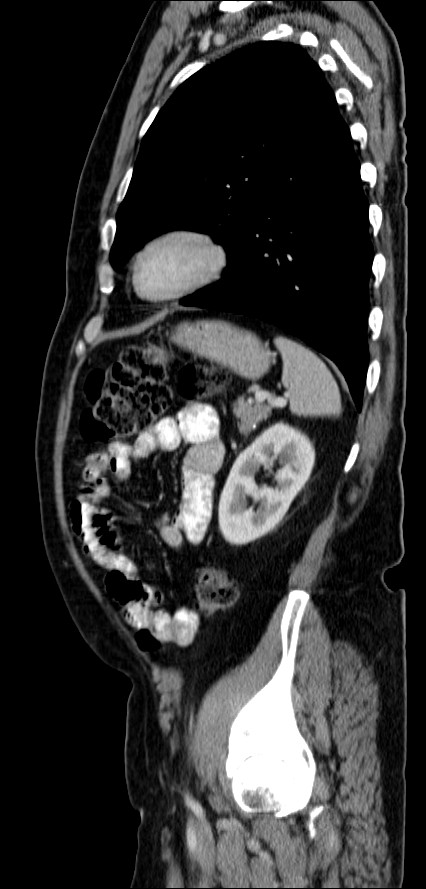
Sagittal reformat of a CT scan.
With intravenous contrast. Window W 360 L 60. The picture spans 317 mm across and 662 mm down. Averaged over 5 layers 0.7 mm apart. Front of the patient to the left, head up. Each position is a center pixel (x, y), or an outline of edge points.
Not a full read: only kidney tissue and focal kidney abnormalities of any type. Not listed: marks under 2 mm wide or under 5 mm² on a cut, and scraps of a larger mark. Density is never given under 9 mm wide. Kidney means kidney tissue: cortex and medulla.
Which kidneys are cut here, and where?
Left kidney tissue: outline (281, 423) (296, 429) (311, 442) (314, 451) (314, 462) (311, 475) (307, 483) (289, 505) (289, 508) (283, 520) (272, 532) (249, 544) (232, 545) (226, 541) (219, 526) (219, 501) (226, 480) (231, 468) (241, 452) (271, 426).
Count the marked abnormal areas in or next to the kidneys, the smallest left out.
None.
No focal lesion is recorded in the left kidney on this cut.